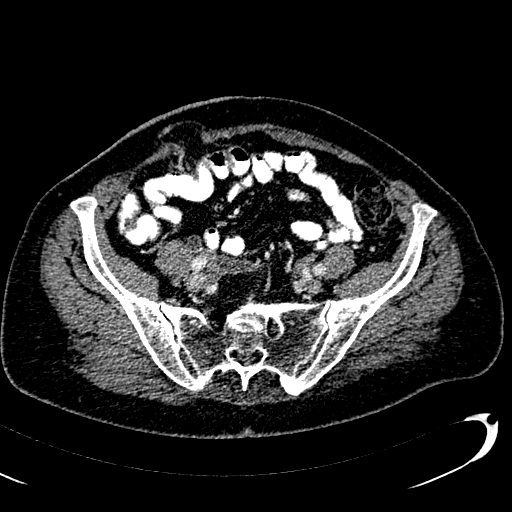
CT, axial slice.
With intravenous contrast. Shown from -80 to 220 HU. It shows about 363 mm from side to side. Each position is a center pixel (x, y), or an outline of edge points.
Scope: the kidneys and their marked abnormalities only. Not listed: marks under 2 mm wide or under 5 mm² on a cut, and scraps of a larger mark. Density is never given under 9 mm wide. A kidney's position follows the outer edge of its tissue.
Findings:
This slice is about 5 cm below the level of the kidneys and shows no kidney.